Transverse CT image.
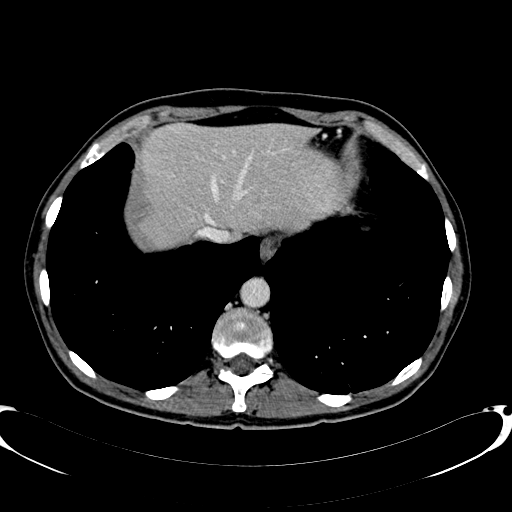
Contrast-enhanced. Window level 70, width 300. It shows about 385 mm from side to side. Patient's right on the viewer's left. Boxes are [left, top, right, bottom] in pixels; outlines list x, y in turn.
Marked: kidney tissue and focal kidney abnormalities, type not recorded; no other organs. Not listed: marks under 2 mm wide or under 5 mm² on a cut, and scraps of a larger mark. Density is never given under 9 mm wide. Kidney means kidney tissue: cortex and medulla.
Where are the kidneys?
The slice lies above the level of the kidneys, by about 5 cm; no kidney tissue is cut.
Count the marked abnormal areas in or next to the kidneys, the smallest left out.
None.